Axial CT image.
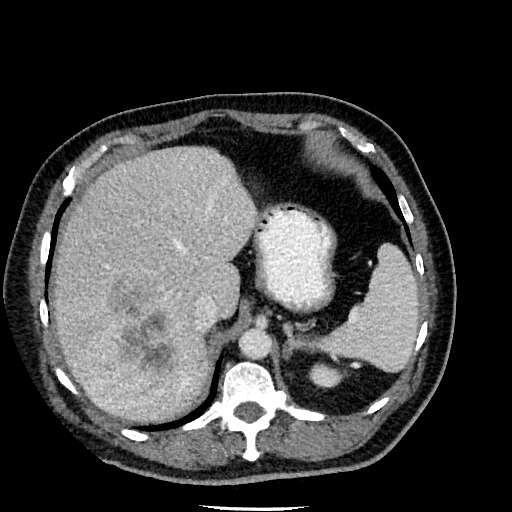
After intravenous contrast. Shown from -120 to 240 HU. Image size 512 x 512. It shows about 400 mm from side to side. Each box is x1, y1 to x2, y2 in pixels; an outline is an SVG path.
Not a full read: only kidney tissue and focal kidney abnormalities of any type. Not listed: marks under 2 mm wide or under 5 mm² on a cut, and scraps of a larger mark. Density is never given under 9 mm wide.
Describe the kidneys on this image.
No right kidney on this image. Left kidney tissue: outline M316 367H326L336 371L340 376L339 381L335 385L329 387L322 386L315 383L311 377V373L313 369Z; the slice crosses its upper third.
No focal lesion is recorded in the left kidney on this cut.